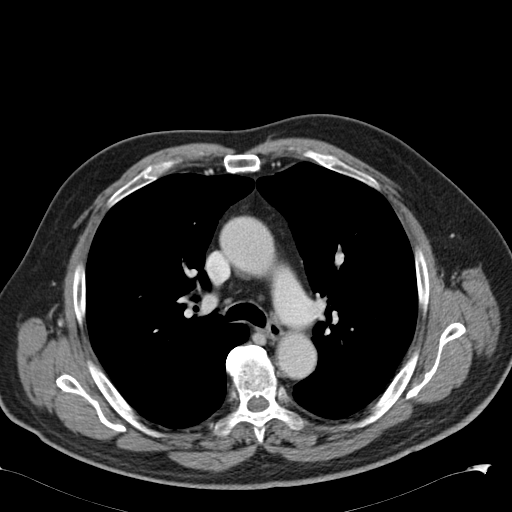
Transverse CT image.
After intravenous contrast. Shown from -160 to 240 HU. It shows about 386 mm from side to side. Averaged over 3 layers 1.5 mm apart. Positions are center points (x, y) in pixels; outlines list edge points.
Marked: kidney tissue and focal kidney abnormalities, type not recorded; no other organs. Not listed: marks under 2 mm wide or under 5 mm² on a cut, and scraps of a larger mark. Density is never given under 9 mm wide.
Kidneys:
No kidney is on this slice, which lies about 21 cm above the level of the kidney.